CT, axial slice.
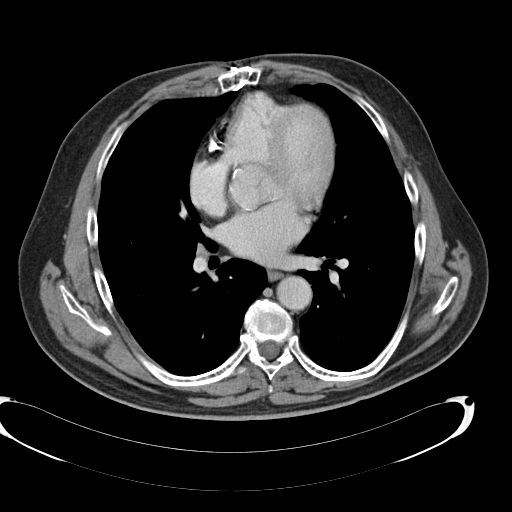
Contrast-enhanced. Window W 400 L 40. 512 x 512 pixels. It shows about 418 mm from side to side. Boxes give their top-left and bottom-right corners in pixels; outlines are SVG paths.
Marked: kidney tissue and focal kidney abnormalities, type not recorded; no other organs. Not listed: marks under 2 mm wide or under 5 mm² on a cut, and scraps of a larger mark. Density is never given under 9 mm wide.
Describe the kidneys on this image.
The slice lies above the level of the kidneys, by roughly 13 cm; no kidney tissue is cut.